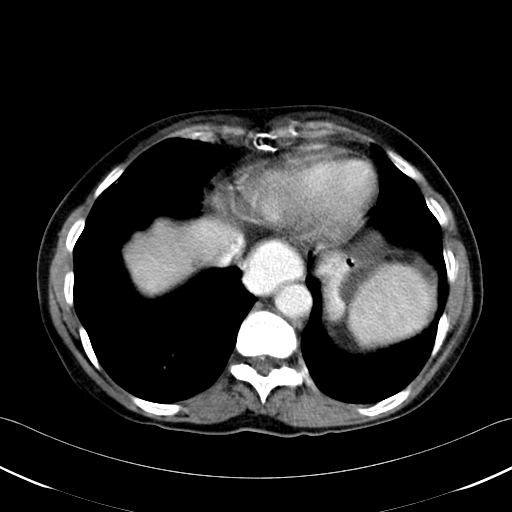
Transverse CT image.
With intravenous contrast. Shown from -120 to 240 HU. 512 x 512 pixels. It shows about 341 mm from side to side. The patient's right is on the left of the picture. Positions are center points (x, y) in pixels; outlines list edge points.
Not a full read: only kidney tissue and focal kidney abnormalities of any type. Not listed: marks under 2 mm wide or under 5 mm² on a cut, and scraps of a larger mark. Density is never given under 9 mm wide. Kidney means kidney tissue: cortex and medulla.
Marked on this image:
No kidney is on this slice, which lies roughly 3 cm above the level of the kidneys.